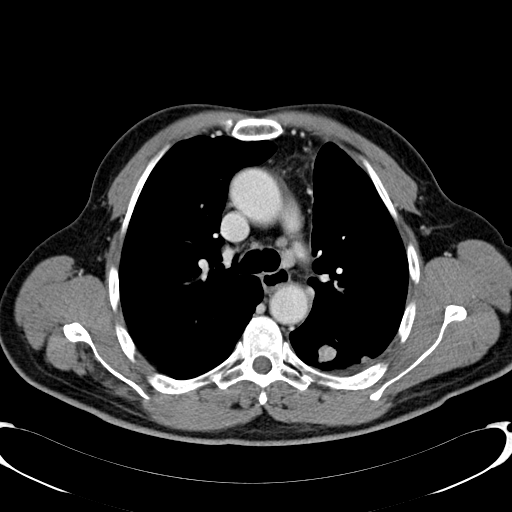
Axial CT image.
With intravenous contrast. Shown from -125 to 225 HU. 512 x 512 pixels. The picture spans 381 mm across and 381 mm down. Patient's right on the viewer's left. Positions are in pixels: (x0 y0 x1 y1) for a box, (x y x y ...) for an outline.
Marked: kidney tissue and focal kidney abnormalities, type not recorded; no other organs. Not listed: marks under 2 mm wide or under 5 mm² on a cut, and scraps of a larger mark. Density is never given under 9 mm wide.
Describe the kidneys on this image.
No kidney is on this slice, which lies roughly 19 cm above the level of the kidneys.